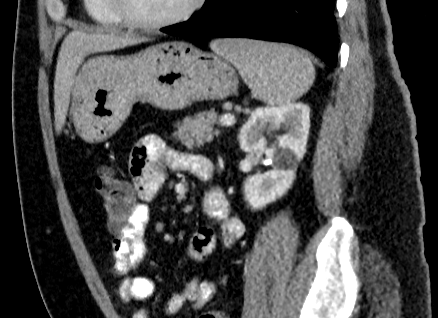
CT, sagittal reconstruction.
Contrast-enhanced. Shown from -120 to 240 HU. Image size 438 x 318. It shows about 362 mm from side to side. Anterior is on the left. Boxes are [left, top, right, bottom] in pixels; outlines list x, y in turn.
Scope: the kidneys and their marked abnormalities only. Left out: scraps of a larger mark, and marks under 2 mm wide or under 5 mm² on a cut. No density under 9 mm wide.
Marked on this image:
Left kidney tissue: outline [294, 102, 301, 102, 305, 104, 310, 110, 310, 131, 307, 140, 305, 154, 300, 161, 289, 150, 280, 147, 277, 148, 274, 157, 274, 163, 278, 168, 283, 170, 295, 169, 293, 183, 287, 192, 281, 197, 263, 208, 253, 209, 250, 207, 244, 194, 246, 181, 251, 176, 264, 174, 271, 170, 272, 163, 267, 157, 267, 152, 276, 145, 279, 137, 287, 132, 278, 126, 267, 130, 264, 134, 265, 151, 253, 152, 244, 151, 242, 149, 240, 145, 241, 130, 255, 110, 262, 107, 282, 106].
2.3 x 1.8 cm focal lesion of the left kidney, interpolar region, at [273, 146, 300, 171]; mean about 20 HU, hypodense to the adjacent parenchyma (145 HU).